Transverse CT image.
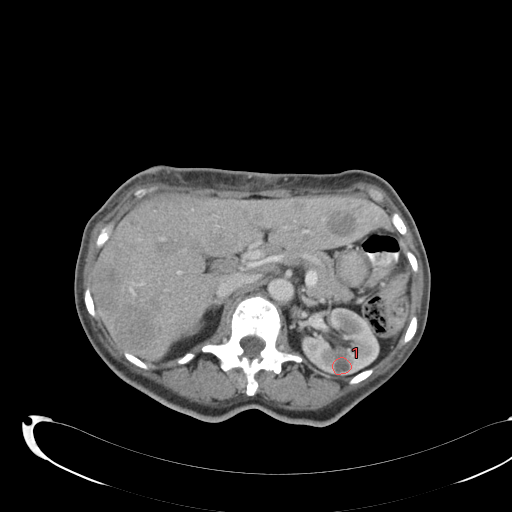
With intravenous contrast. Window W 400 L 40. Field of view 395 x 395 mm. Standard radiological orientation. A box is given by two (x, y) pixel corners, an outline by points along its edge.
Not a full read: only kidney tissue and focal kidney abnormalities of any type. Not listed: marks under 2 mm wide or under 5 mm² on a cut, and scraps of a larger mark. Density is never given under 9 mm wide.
Right kidney tissue: (187, 319)-(207, 337). Left kidney tissue: outline (334, 309) (345, 309) (348, 311) (352, 311) (358, 315) (370, 328) (379, 344) (378, 356) (368, 365) (351, 374) (345, 374) (350, 368) (349, 364) (345, 360) (341, 359) (335, 363) (334, 368) (336, 373) (327, 372) (315, 365) (303, 350) (303, 340) (307, 336) (318, 340) (324, 340) (329, 347) (336, 350) (342, 348) (348, 349) (351, 346) (350, 340) (352, 335) (340, 327) (335, 328) (331, 323) (331, 311), cut through its interpolar region.
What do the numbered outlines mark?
1. Focal lesion of the left kidney, posterior part, 12 by 12 mm, about 15 HU inside, near water density.